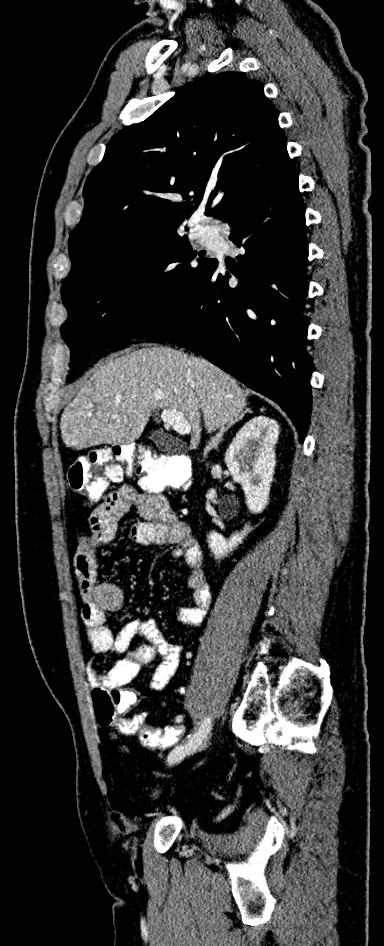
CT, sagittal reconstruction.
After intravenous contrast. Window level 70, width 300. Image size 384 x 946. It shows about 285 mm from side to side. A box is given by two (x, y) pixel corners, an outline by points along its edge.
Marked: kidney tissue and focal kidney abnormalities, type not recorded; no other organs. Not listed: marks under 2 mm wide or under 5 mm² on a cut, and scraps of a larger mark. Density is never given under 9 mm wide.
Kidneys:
Right kidney tissue: in two parts, outline (246, 526) (251, 527) (251, 531) (245, 534) (242, 537) (241, 542) (239, 544) (237, 544) (229, 553) (223, 556) (219, 556) (216, 555) (213, 552) (210, 543) (210, 536) (212, 534) (220, 534) (223, 538) (228, 540) (232, 538) (241, 529) and outline (256, 416) (265, 416) (275, 421) (279, 426) (279, 433) (274, 451) (275, 465) (267, 503) (261, 510) (253, 511) (246, 502) (246, 495) (242, 487) (236, 483) (232, 478) (228, 466) (225, 462) (225, 456) (233, 439) (243, 428) (244, 425).
No abnormality is recorded in the right kidney on this cut.